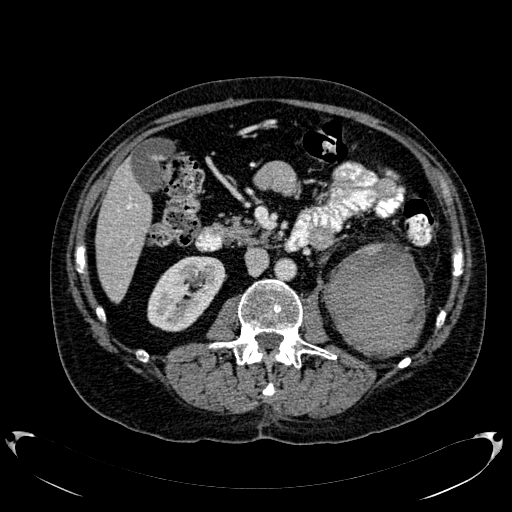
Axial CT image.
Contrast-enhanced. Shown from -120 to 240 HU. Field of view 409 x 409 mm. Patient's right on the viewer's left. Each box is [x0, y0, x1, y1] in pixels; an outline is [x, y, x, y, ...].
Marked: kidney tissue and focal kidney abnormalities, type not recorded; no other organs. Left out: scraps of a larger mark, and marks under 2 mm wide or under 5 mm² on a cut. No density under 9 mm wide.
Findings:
Right kidney [146, 254, 227, 334]. The left renal parenchyma is at [353, 240, 386, 256].
[{"finding": "focal lesion", "kidney": "left", "size": "91 by 84 mm", "density": "mean about 55 HU, similar to the adjacent parenchyma (70 HU)", "location": "outline [385, 245, 398, 245, 405, 247, 419, 273, 422, 285, 424, 287, 423, 330, 412, 347, 396, 354, 374, 357, 355, 348, 344, 340, 335, 326, 331, 311, 330, 309, 328, 310, 328, 308, 326, 307, 325, 293, 326, 284, 342, 259, 348, 257, 354, 252, 371, 254]"}]
No focal lesion is recorded in the right kidney on this cut.